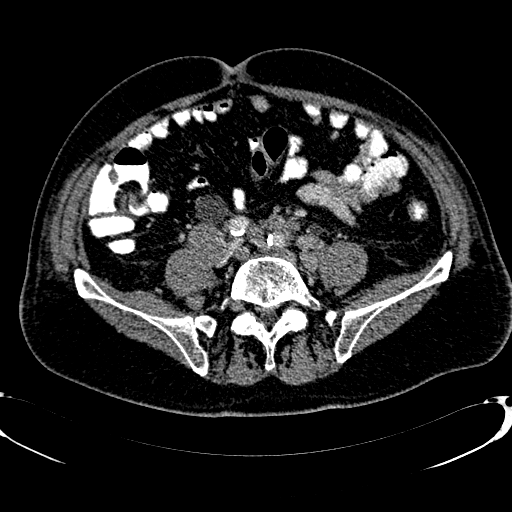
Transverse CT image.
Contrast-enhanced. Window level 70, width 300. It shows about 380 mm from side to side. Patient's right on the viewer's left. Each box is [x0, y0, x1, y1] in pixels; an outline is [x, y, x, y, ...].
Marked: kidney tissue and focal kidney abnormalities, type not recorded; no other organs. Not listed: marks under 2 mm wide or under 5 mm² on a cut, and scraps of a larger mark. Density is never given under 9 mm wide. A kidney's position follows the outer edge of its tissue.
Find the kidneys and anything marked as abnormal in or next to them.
No kidney is on this slice, which lies roughly 5 cm below the level of the kidneys.